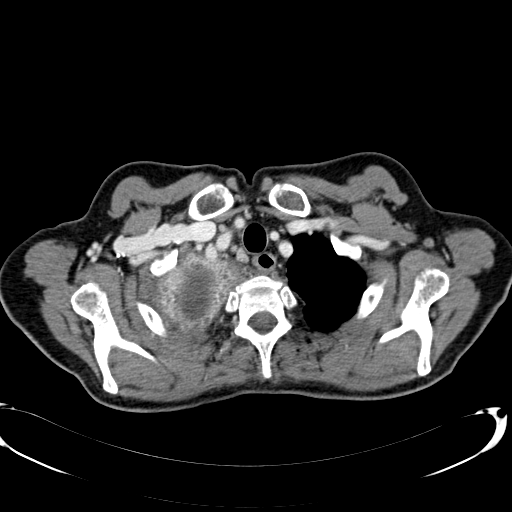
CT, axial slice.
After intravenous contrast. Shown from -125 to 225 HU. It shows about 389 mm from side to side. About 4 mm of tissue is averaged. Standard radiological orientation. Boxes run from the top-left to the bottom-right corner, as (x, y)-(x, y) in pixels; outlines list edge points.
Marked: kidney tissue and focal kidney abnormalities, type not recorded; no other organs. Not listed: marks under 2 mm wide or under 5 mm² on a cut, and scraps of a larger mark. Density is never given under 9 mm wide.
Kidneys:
No kidney is on this slice, which lies about 26 cm above the level of the kidney.